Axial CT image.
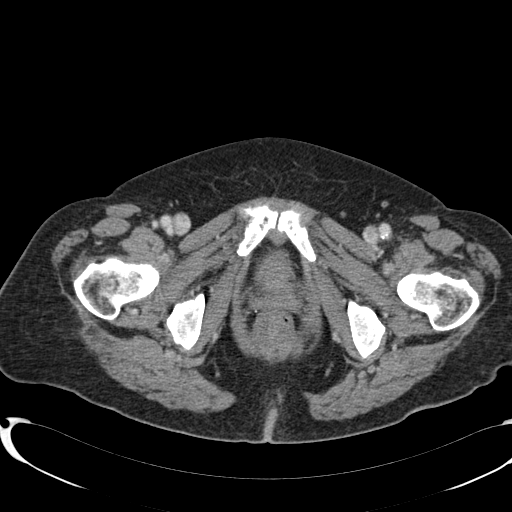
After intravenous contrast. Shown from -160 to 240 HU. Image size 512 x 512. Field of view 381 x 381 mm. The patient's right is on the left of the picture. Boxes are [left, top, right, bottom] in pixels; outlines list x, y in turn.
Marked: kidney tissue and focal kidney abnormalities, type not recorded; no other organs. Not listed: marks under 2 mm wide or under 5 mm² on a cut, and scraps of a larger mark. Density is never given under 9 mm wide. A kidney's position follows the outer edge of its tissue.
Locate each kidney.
The slice lies below the level of the kidneys, by about 18 cm; no kidney tissue is cut.
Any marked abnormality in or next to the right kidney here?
No.
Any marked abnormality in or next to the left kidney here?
No.